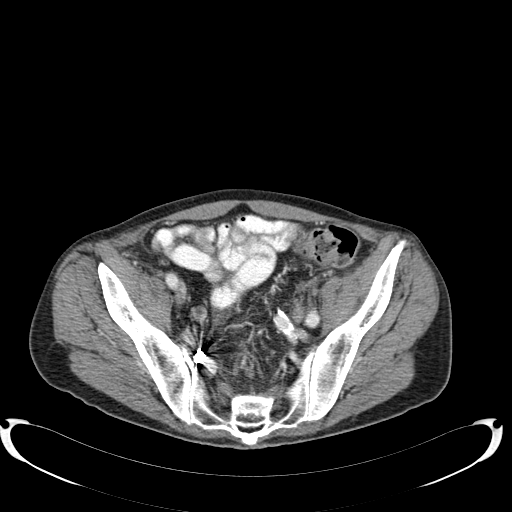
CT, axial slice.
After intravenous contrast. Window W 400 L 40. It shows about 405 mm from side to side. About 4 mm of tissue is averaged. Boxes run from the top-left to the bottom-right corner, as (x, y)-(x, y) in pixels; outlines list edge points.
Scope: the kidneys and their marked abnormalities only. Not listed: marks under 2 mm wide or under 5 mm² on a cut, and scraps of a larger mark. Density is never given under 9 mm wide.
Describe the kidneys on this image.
This slice is about 9 cm below the level of the kidney and shows no kidney.